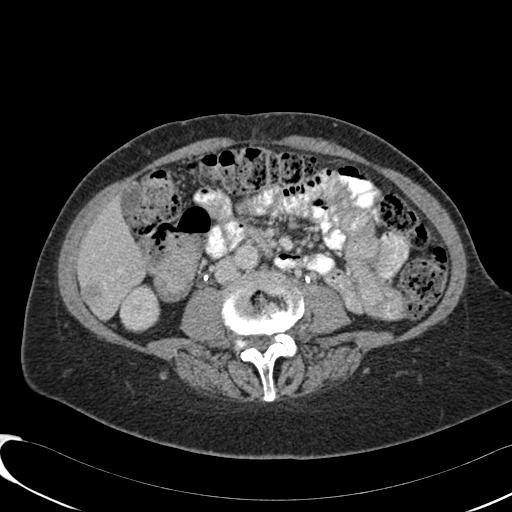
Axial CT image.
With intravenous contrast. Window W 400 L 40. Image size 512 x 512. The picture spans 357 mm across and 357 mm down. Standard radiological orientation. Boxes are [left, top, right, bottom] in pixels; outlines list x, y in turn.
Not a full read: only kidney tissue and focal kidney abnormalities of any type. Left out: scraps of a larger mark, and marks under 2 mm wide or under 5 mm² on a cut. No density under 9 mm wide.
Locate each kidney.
Right kidney tissue: outline [141, 287, 151, 288, 152, 292, 158, 298, 159, 309, 161, 310, 161, 313, 159, 314, 158, 321, 154, 323, 151, 327, 144, 328, 143, 330, 129, 330, 125, 327, 122, 319, 120, 318, 121, 306, 123, 306, 123, 303, 125, 302, 126, 298, 133, 291]; the slice crosses its lower third. The left kidney ends at about this level.
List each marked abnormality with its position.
The right kidney shows no marked abnormality here.